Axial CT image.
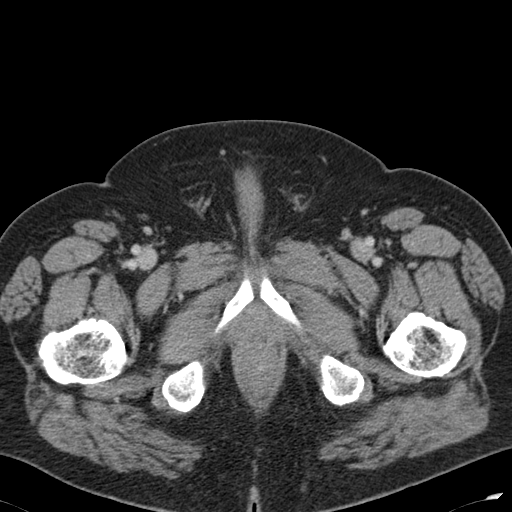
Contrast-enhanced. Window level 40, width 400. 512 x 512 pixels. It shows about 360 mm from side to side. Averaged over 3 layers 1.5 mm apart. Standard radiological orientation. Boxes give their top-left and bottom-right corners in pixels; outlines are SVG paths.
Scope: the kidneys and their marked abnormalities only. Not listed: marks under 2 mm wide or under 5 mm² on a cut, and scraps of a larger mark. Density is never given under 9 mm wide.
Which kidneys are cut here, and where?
The slice lies below the level of the kidneys, by about 24 cm; no kidney tissue is cut.
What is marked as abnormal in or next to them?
None.